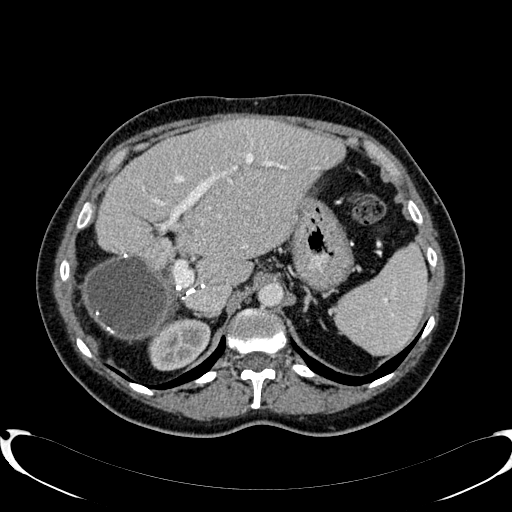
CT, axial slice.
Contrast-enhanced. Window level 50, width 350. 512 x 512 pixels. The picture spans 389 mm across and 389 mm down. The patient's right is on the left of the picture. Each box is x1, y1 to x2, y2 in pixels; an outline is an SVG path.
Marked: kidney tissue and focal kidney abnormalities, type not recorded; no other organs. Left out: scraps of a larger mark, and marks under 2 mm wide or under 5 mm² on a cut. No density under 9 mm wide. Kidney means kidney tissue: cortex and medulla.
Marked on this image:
Right kidney x1=147 y1=318 x2=213 y2=373, cut through its upper pole. No left kidney on this image.
No focal lesion is recorded in the right kidney on this cut.